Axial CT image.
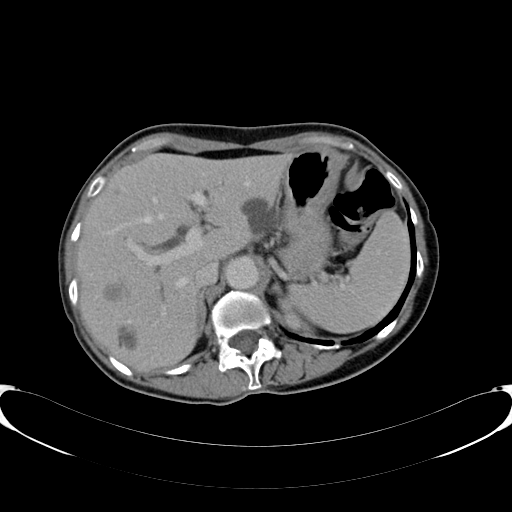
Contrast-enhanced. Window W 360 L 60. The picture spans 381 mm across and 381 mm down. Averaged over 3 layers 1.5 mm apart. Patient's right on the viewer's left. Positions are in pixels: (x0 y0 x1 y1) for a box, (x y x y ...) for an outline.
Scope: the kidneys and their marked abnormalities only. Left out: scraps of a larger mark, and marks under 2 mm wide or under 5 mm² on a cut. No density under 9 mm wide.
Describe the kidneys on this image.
No right kidney on this image. Left kidney tissue: (276 295 317 337), cut through its upper pole.
No focal abnormality is marked in the left kidney on this image.